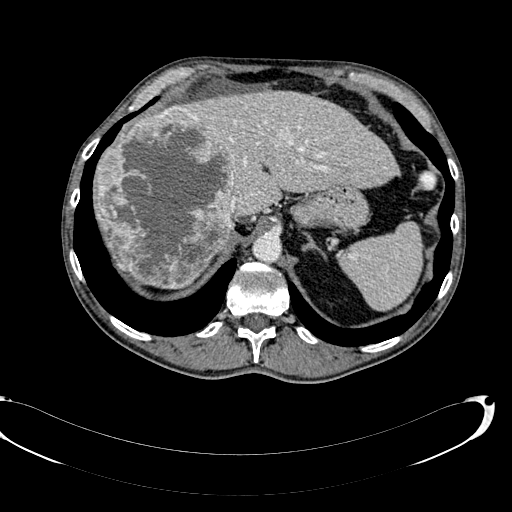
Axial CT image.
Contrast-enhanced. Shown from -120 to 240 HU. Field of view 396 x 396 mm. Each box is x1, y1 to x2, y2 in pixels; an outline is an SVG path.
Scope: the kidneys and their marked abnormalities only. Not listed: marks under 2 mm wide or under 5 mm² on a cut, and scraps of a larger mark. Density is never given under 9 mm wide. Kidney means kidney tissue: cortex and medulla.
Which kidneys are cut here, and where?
The slice lies above the level of the kidney, by less than 3 cm; no kidney tissue is cut.
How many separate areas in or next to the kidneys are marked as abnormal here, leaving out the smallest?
None.